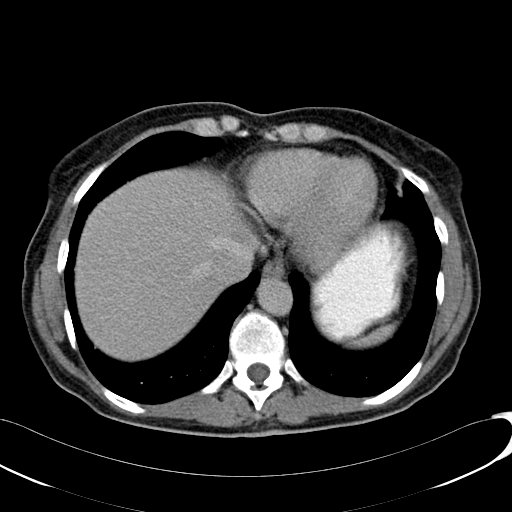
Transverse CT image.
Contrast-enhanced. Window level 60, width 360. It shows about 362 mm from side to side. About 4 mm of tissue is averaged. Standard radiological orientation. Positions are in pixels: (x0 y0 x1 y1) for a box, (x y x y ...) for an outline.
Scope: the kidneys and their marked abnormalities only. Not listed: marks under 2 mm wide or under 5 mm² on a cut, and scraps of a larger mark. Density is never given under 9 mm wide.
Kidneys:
The slice lies above the level of the kidneys, by roughly 3 cm; no kidney tissue is cut.